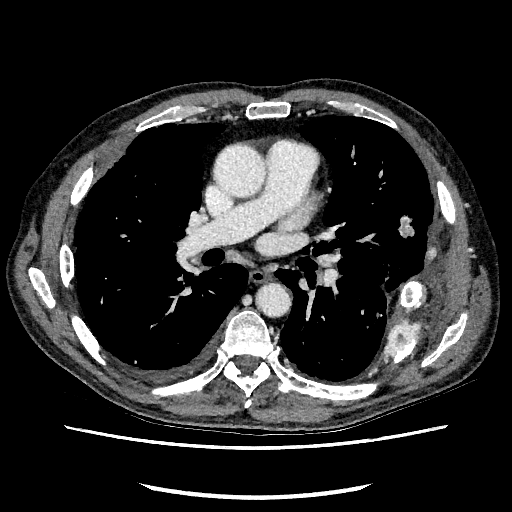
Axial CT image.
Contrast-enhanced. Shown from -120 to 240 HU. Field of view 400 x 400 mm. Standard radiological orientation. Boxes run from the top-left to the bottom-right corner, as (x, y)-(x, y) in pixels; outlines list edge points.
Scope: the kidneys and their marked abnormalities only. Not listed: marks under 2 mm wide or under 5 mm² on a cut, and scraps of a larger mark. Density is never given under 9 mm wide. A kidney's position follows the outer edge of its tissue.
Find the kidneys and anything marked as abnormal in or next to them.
The slice lies above the level of the kidneys, by about 12 cm; no kidney tissue is cut.